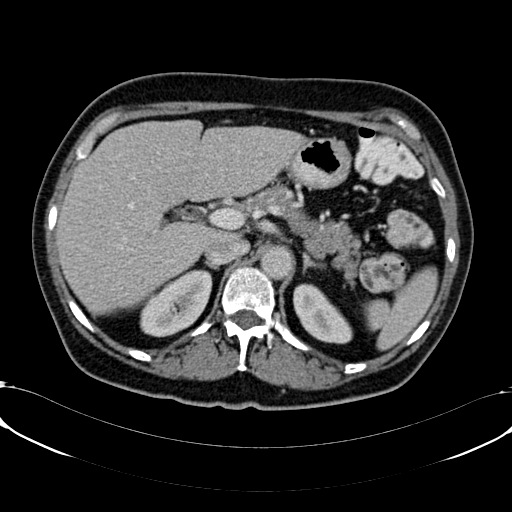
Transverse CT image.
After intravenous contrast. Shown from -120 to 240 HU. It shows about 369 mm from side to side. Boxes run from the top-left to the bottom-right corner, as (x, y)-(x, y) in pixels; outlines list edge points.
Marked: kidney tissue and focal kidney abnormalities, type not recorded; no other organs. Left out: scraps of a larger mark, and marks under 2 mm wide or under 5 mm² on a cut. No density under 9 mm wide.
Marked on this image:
Right kidney tissue: (138, 267)-(214, 340), at the level of its upper third. Left kidney (292, 282)-(354, 346), at the level of its upper third.
No abnormality is recorded in either kidney on this cut.